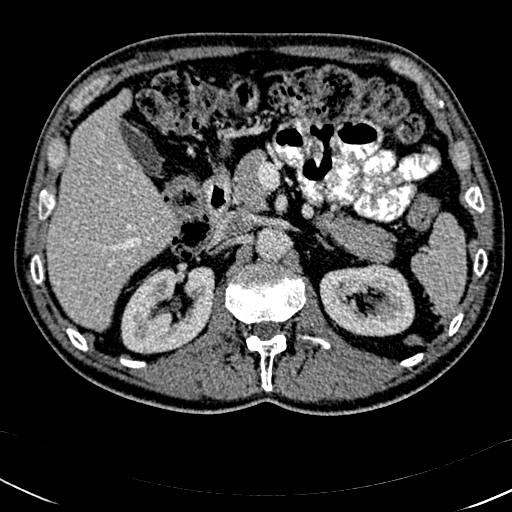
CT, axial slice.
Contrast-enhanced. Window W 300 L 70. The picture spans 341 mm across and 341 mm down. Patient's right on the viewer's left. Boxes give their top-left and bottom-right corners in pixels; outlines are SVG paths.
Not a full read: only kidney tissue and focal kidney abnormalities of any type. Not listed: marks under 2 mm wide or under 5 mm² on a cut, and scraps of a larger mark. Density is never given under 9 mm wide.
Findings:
Right kidney x1=120 y1=267 x2=217 y2=356. The left renal parenchyma is at x1=318 y1=262 x2=416 y2=338.
No lesion is recorded in either kidney on this cut.